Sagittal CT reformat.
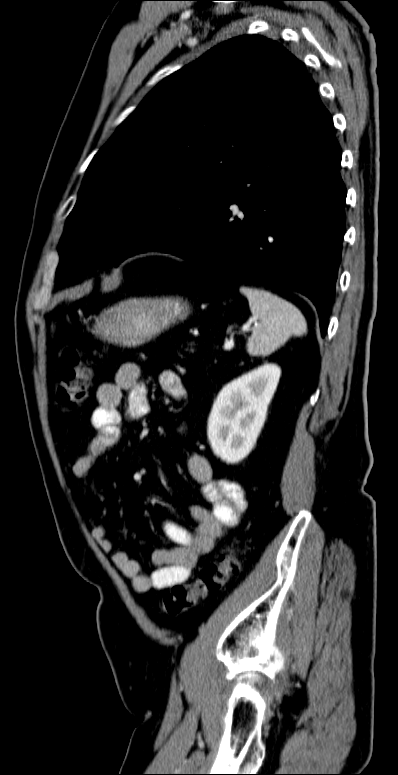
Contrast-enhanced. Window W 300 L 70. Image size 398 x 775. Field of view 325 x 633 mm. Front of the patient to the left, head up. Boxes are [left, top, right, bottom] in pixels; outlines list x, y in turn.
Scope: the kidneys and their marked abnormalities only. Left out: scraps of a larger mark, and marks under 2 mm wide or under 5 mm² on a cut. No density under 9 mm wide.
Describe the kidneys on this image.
Left kidney tissue: [206, 361, 283, 466].
The left kidney shows no marked abnormality here.